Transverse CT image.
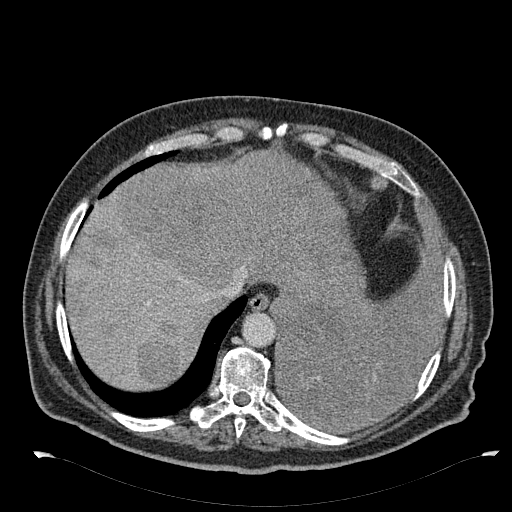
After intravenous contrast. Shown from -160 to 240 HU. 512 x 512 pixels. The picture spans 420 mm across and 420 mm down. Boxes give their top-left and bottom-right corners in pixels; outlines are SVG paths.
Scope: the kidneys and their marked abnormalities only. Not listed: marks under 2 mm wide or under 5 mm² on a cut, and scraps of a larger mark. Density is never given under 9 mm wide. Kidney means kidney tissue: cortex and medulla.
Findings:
This slice is about 7 cm above the level of the kidneys and shows no kidney.